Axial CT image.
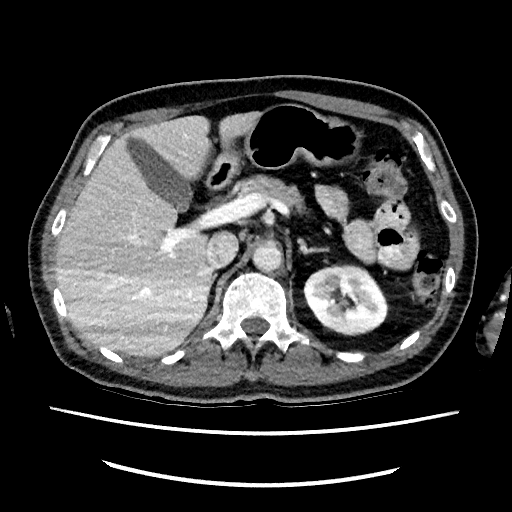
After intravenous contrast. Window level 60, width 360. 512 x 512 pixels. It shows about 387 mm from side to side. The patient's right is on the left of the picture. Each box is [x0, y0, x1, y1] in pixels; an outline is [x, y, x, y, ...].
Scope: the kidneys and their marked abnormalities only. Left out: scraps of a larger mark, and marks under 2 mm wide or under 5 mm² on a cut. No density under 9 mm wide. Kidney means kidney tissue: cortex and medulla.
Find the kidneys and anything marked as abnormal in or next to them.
The right renal fossa holds no kidney. The left renal parenchyma is at [302, 264, 388, 336]; the slice crosses its upper pole.
The left kidney shows no marked focal abnormality here.